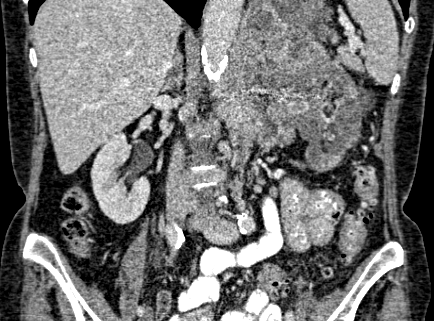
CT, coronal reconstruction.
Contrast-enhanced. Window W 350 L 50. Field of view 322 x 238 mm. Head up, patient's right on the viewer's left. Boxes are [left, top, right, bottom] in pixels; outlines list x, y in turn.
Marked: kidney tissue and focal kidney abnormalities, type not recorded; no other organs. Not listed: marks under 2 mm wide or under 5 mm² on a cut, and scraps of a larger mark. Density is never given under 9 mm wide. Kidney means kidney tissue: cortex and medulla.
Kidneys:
Right kidney tissue: [89, 131, 151, 226]. The left kidney is absent.
No focal abnormality is marked in the right kidney on this image.